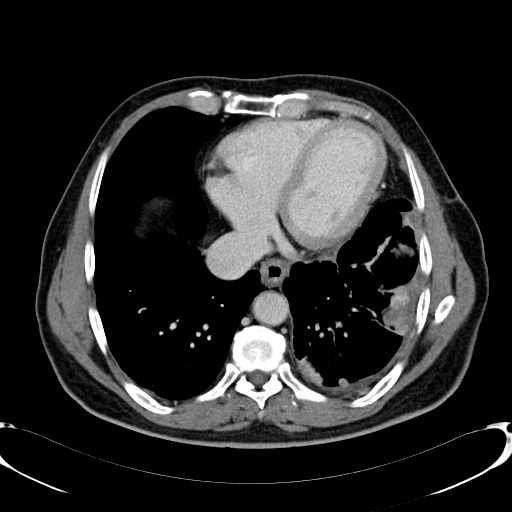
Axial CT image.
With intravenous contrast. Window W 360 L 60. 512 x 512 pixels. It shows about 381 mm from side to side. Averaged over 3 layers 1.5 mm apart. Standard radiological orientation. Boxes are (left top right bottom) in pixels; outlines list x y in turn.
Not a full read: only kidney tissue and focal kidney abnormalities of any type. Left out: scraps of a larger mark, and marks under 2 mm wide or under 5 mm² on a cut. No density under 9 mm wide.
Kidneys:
This slice is roughly 10 cm above the level of the kidneys and shows no kidney.